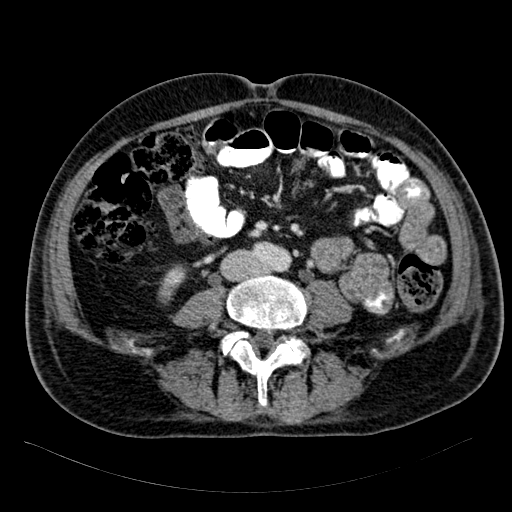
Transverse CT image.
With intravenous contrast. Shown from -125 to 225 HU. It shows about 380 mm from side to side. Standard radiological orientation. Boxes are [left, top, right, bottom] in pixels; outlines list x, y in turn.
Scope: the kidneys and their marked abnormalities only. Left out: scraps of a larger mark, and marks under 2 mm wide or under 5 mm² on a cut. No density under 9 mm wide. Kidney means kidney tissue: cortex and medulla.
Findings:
Right kidney tissue: outline [175, 269, 182, 269, 185, 271, 185, 280, 182, 284, 175, 289, 171, 300, 163, 303, 162, 302, 162, 287, 166, 283, 168, 274]; the slice crosses its lower pole. The left kidney is not seen on this cut.
No focal lesion is recorded in the right kidney on this cut.